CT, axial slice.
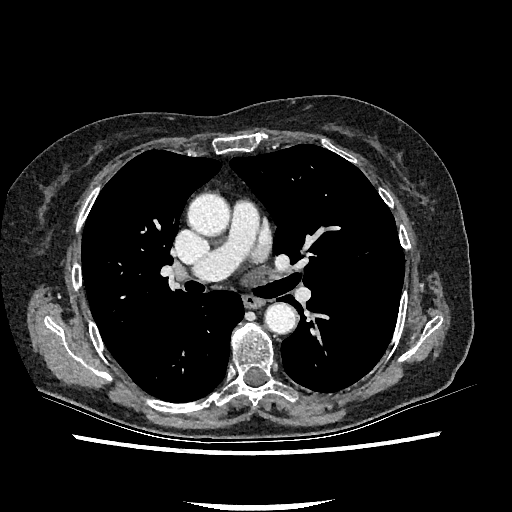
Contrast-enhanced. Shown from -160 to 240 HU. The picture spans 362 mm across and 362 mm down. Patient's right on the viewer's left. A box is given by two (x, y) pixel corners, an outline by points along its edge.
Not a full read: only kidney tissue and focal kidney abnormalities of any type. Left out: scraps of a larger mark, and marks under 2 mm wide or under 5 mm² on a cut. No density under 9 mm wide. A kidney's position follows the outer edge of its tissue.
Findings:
No kidney is on this slice, which lies roughly 15 cm above the level of the kidneys.